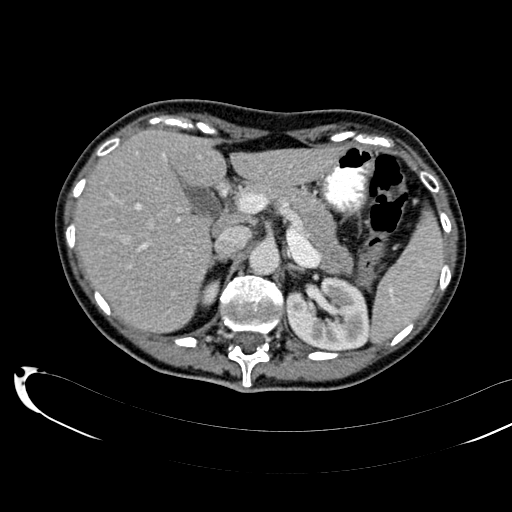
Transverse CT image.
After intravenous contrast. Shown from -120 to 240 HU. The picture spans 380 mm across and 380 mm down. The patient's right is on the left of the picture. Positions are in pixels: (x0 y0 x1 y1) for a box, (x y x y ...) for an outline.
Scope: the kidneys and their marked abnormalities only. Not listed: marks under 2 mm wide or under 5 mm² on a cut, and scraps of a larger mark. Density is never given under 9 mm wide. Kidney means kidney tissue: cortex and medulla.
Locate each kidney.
Right kidney tissue: (199 281 219 307), cut through its upper pole. Left kidney (285 276 371 353), at the level of its mid portion.
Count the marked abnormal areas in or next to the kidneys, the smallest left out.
None.
No focal abnormality is marked in either kidney on this image.